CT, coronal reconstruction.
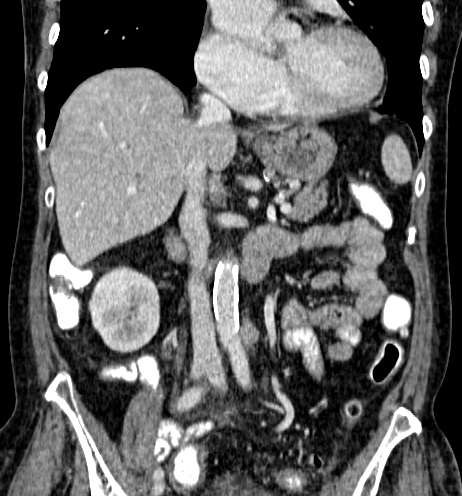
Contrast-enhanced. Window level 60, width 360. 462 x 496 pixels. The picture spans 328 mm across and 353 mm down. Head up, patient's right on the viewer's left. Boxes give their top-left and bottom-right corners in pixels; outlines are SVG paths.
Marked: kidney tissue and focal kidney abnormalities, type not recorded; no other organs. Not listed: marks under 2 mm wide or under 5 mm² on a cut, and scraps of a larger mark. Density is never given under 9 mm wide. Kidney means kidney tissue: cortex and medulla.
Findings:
The right renal parenchyma is at x1=89 y1=268 x2=162 y2=354. The left kidney is not seen on this cut.
No focal abnormality is marked in the right kidney on this image.